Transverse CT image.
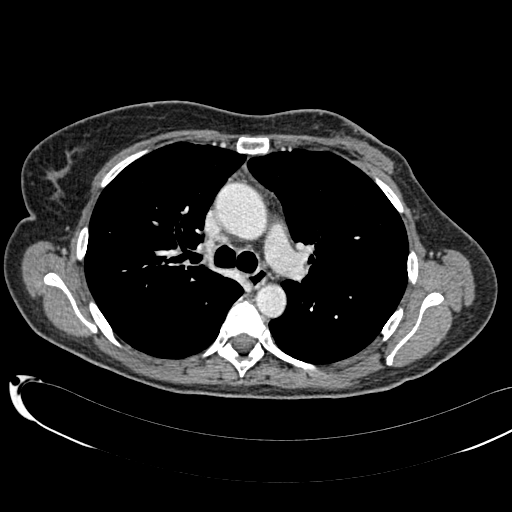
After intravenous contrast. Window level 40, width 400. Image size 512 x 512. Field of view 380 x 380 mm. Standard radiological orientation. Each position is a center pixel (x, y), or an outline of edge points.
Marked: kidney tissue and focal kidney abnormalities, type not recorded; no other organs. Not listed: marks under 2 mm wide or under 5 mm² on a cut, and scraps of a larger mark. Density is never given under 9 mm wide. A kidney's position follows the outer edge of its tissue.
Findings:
The slice lies above the level of the kidneys, by about 16 cm; no kidney tissue is cut.